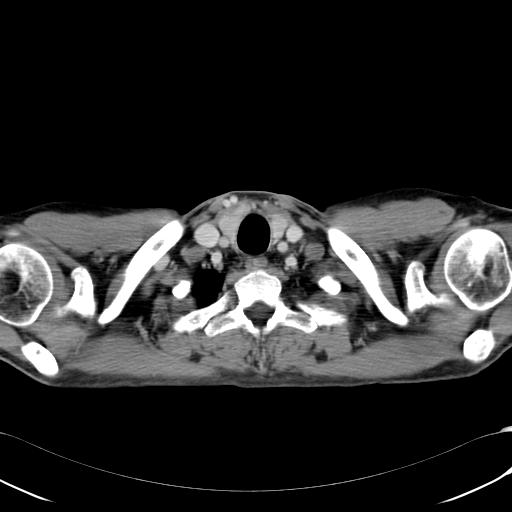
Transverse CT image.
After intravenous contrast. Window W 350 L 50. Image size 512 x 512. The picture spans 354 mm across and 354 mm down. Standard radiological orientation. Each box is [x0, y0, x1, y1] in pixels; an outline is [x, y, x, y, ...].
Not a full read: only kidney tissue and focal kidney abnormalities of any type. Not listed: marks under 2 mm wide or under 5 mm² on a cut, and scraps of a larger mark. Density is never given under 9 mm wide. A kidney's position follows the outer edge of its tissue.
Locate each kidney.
The slice lies above the level of the kidneys, by about 30 cm; no kidney tissue is cut.
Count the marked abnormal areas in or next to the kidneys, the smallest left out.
None.